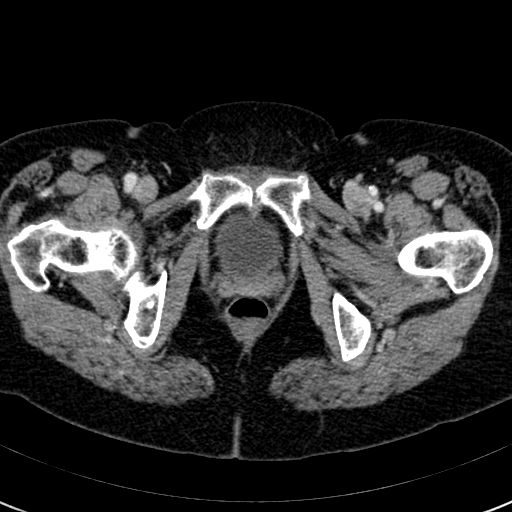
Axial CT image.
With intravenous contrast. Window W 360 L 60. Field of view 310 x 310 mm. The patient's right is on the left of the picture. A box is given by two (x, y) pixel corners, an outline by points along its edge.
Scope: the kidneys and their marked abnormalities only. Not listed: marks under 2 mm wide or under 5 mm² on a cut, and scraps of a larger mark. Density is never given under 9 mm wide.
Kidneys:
The slice lies below the level of the kidneys, by about 22 cm; no kidney tissue is cut.